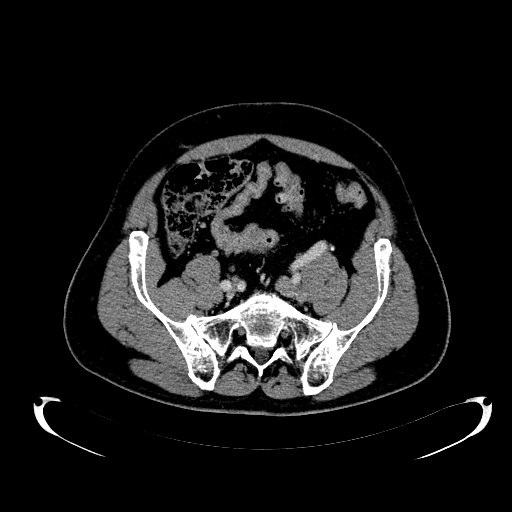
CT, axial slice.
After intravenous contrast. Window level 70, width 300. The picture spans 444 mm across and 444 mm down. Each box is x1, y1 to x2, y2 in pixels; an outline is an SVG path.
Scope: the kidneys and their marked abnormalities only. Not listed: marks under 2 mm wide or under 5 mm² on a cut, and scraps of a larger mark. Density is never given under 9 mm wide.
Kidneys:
This slice is roughly 7 cm below the level of the kidneys and shows no kidney.